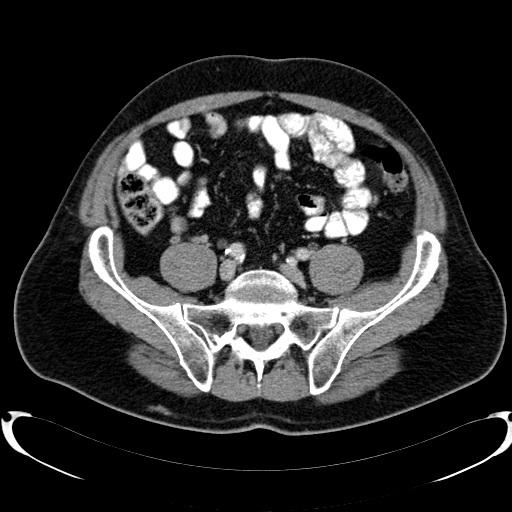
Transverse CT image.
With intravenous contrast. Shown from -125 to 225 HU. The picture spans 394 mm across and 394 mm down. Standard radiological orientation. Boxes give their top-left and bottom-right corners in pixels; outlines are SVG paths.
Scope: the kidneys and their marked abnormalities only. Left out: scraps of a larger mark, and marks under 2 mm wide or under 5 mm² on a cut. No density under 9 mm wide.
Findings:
The slice lies below the level of the kidneys, by roughly 7 cm; no kidney tissue is cut.